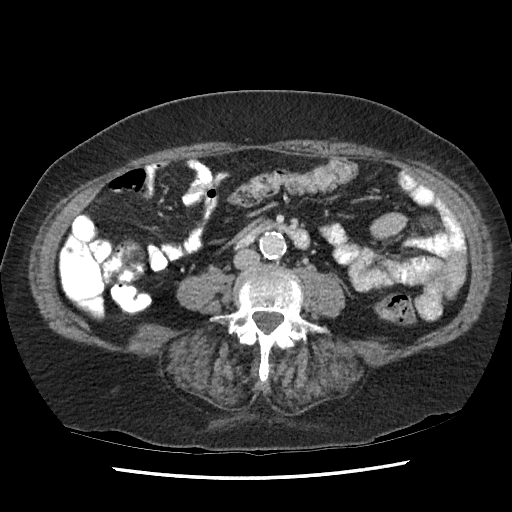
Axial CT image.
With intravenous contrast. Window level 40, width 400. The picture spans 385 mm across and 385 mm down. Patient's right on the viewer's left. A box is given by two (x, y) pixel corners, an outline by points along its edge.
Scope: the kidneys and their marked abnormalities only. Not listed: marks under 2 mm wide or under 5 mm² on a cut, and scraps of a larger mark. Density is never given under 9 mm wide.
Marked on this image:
No kidney is on this slice, which lies less than 3 cm below the level of the kidneys.